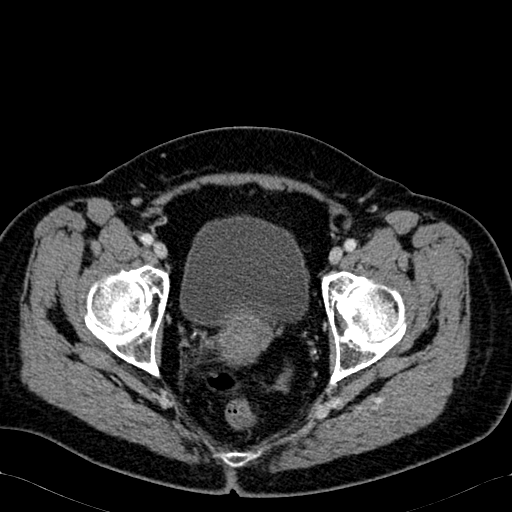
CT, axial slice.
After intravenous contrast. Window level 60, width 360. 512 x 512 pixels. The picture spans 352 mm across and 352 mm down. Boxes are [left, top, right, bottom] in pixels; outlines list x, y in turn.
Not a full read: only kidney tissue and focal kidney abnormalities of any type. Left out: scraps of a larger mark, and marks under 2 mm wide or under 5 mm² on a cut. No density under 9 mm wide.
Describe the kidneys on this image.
The slice lies below the level of the kidney, by roughly 15 cm; no kidney tissue is cut.